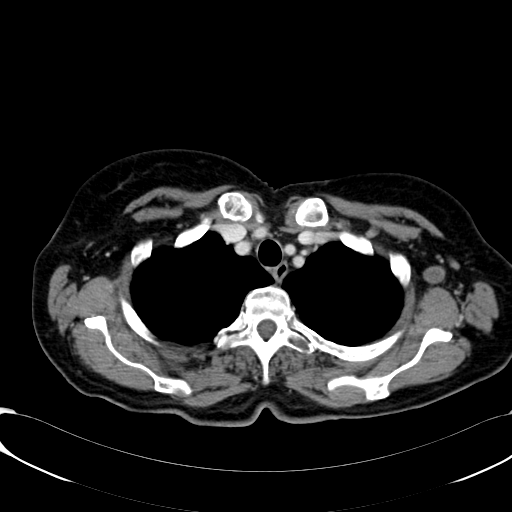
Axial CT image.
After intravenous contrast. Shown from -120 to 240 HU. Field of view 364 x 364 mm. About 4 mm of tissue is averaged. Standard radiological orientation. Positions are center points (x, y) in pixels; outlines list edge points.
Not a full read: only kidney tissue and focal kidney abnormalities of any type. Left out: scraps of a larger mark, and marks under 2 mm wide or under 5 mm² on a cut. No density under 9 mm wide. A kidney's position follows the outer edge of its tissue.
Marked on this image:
No kidney is on this slice, which lies about 25 cm above the level of the kidneys.